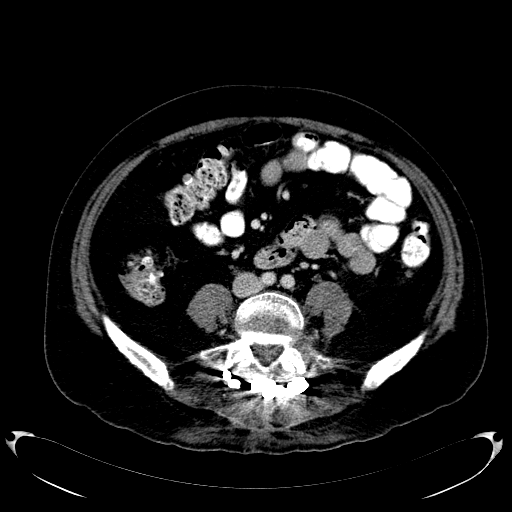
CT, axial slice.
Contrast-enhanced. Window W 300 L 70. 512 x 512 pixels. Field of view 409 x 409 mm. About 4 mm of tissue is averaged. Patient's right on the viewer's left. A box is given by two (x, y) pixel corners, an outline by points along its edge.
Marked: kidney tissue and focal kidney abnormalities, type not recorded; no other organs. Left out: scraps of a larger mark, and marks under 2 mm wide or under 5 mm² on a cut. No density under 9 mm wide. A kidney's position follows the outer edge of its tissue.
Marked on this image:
No kidney is on this slice, which lies roughly 3 cm below the level of the kidneys.